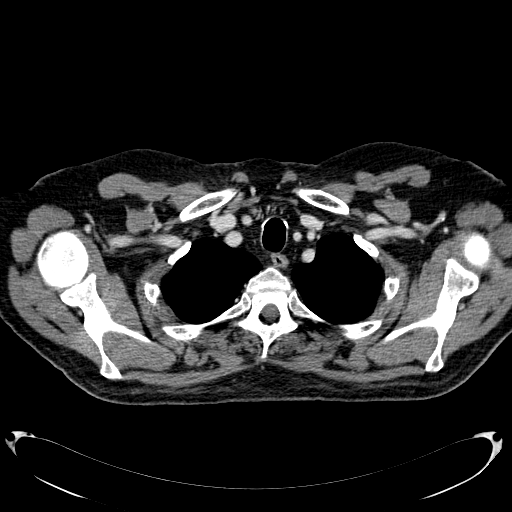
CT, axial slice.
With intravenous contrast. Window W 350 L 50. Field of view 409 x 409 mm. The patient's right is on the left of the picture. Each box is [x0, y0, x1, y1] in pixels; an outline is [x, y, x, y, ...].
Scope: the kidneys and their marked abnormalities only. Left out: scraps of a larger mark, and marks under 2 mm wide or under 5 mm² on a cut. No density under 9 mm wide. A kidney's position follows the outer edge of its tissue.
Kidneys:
No kidney is on this slice, which lies roughly 23 cm above the level of the kidneys.